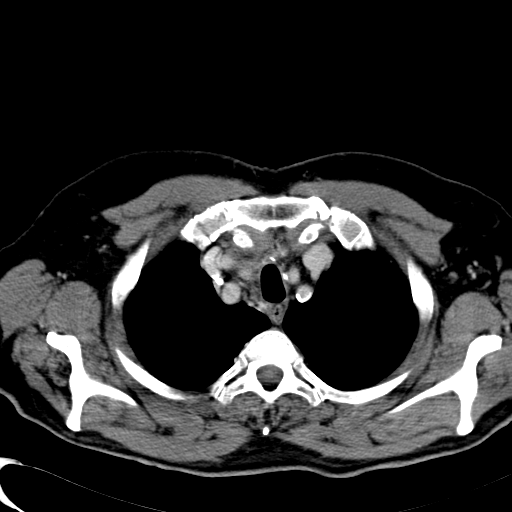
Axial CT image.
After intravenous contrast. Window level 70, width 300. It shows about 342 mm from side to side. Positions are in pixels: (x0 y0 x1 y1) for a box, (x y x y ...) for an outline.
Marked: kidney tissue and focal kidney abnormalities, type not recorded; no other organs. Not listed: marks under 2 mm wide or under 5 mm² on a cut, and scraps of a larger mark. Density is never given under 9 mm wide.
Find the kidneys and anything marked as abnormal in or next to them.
The slice lies above the level of the kidneys, by about 24 cm; no kidney tissue is cut.